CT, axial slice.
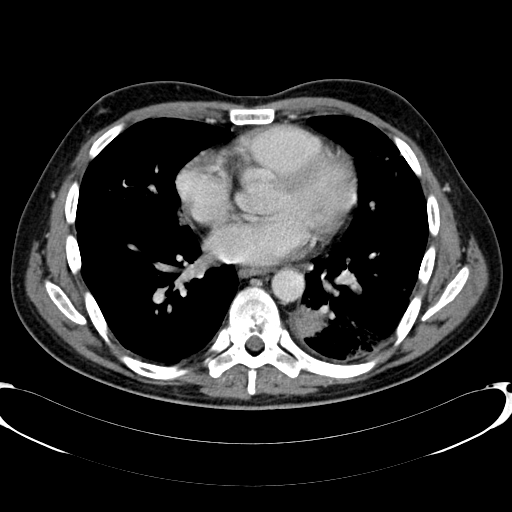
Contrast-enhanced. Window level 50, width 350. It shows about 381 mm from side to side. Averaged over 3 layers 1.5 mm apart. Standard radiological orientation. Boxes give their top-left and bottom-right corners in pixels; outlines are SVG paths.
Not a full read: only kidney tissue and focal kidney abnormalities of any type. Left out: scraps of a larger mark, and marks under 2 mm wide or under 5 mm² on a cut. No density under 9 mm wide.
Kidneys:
The slice lies above the level of the kidneys, by roughly 9 cm; no kidney tissue is cut.